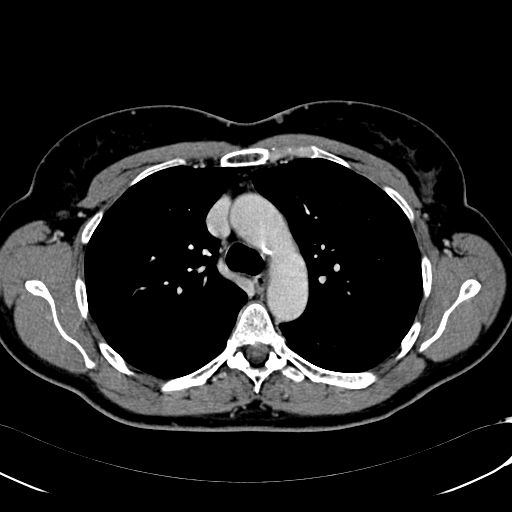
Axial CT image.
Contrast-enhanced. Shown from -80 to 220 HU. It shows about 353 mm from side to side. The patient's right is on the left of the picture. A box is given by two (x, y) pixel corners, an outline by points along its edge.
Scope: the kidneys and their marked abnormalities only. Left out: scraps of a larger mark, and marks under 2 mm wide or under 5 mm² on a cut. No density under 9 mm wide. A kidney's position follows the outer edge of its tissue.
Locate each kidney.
This slice is roughly 18 cm above the level of the kidneys and shows no kidney.
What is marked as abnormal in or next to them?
None.